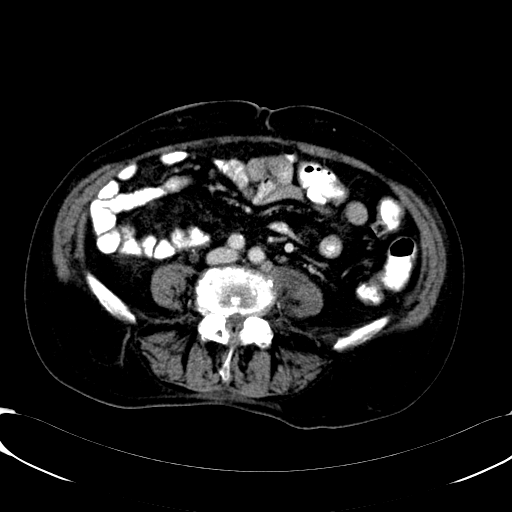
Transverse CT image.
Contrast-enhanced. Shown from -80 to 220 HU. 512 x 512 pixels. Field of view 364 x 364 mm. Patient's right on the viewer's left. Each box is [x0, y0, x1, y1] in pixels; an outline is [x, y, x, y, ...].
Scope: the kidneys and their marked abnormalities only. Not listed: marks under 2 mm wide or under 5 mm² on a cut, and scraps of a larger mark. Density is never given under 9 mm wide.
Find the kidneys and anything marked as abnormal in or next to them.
No kidney is on this slice, which lies less than 3 cm below the level of the kidneys.